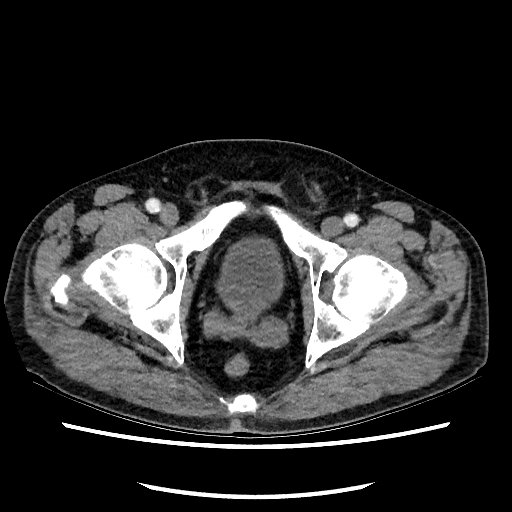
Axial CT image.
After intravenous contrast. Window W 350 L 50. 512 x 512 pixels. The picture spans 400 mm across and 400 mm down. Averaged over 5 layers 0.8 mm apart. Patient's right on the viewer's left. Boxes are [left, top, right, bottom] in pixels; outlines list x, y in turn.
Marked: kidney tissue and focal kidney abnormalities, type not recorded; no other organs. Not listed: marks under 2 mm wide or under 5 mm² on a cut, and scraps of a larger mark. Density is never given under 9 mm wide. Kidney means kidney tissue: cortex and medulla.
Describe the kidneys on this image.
The slice lies below the level of the kidneys, by about 18 cm; no kidney tissue is cut.